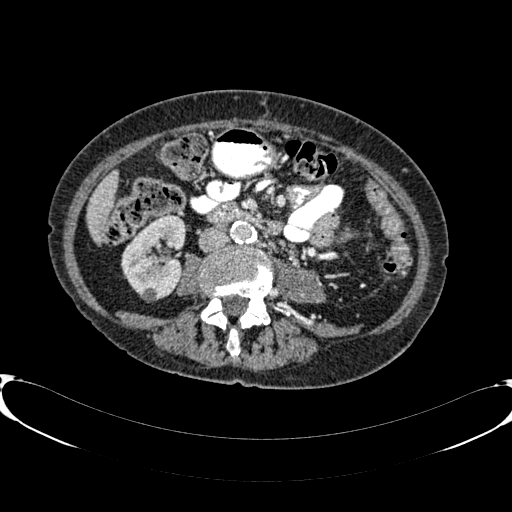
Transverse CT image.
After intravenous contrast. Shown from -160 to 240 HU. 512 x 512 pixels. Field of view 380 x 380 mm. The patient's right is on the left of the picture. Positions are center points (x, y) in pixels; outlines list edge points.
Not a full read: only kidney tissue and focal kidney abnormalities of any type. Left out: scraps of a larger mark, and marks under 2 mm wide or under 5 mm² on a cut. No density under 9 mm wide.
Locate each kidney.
Right kidney tissue: outline (167, 216) (178, 217) (185, 224) (185, 243) (181, 249) (175, 249) (171, 247) (173, 244) (172, 242) (168, 242) (165, 238) (161, 238) (158, 244) (151, 249) (147, 255) (161, 265) (170, 258) (177, 260) (181, 266) (181, 274) (179, 276) (178, 283) (168, 295) (162, 298) (157, 299) (157, 293) (152, 288) (147, 289) (140, 297) (139, 293) (132, 287) (126, 278) (123, 268) (121, 266) (124, 251) (137, 234) (142, 232) (152, 222). The left renal fossa holds no kidney.
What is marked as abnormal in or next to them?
1.2 x 1.0 cm lesion of the right kidney, posterior part, at center (149, 295); attenuation near 15 HU, near water density, lower than the kidney tissue beside it (about 145 HU).